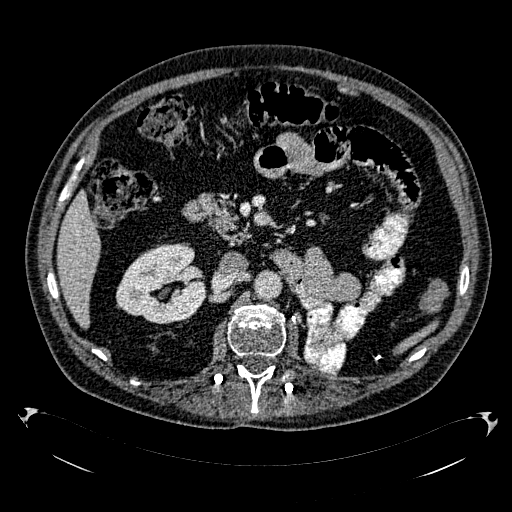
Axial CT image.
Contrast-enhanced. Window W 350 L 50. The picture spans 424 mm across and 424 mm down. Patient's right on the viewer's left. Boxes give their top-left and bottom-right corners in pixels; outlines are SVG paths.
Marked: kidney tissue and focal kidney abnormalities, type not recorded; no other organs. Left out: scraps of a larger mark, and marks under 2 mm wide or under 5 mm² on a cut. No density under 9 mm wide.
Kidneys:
Right kidney tissue: x1=114 y1=244 x2=206 y2=325, cut through its interpolar region. There is no left kidney.
No abnormality is recorded in the right kidney on this cut.